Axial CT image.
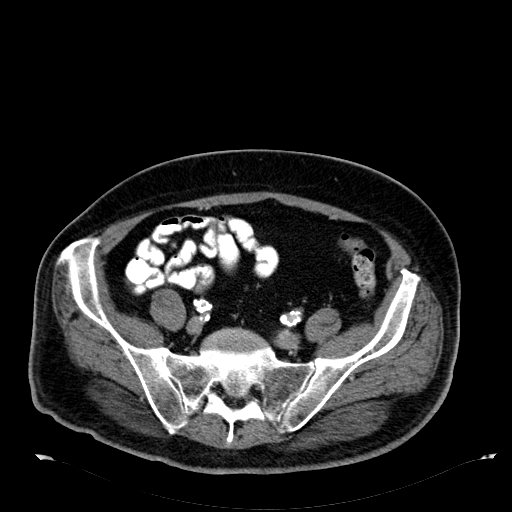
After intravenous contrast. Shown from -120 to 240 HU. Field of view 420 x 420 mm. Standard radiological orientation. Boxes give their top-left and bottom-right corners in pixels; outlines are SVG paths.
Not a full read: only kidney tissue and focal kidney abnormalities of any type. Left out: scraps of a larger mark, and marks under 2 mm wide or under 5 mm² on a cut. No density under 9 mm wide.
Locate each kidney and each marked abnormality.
No kidney is on this slice, which lies roughly 10 cm below the level of the kidneys.